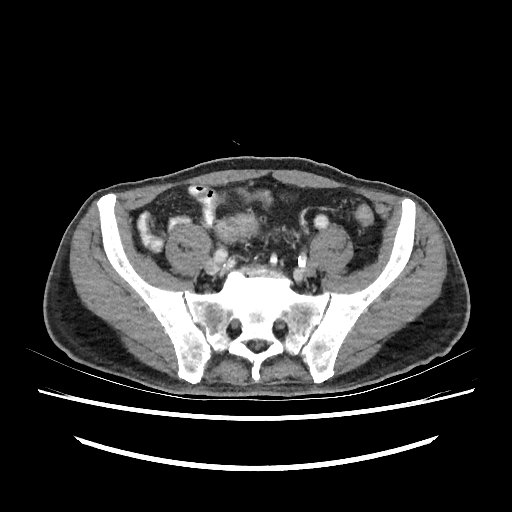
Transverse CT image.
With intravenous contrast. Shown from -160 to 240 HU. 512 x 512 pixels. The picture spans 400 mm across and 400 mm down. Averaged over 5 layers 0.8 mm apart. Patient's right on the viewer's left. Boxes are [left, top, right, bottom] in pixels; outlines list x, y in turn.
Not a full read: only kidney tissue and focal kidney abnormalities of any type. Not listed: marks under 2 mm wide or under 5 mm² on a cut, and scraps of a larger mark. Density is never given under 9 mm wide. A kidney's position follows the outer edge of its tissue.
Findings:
The slice lies below the level of the kidneys, by roughly 8 cm; no kidney tissue is cut.